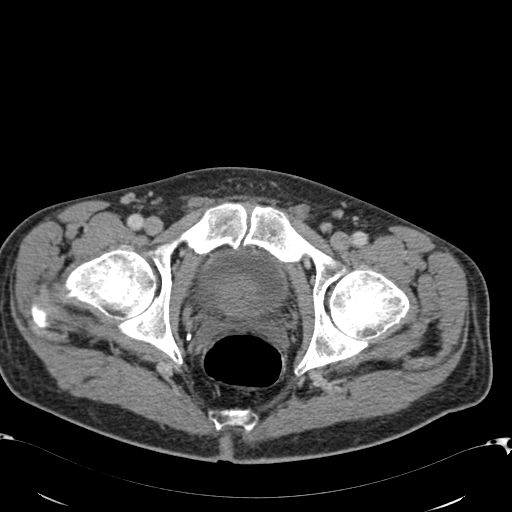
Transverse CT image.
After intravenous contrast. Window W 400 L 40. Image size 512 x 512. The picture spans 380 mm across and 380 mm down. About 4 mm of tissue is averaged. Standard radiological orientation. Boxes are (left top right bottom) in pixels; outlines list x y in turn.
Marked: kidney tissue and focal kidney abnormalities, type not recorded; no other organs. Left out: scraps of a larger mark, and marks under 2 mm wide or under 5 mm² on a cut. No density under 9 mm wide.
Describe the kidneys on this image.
No kidney is on this slice, which lies roughly 11 cm below the level of the kidneys.